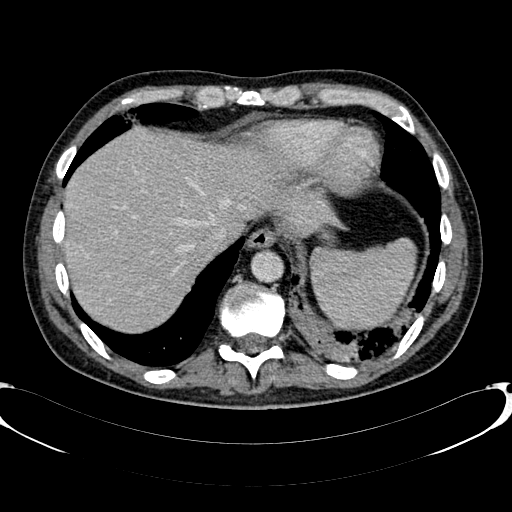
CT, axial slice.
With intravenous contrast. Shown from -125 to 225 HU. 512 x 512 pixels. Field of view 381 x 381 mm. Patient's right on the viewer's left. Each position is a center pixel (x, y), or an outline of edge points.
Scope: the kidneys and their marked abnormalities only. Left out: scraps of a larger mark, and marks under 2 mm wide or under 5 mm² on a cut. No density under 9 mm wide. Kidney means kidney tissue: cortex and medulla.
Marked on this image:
This slice is about 3 cm above the level of the kidneys and shows no kidney.